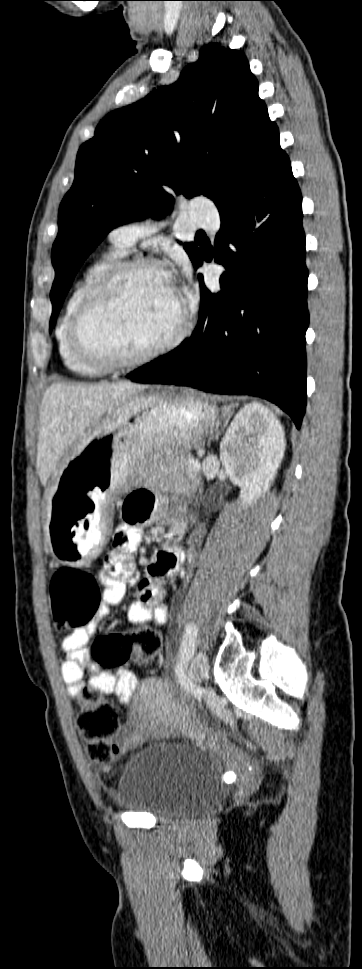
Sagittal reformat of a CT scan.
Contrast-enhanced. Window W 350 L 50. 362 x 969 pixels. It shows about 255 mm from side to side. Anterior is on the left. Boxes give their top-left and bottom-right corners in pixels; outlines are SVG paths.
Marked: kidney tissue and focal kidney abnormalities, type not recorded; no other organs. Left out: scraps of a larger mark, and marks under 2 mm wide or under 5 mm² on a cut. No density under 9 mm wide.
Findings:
Left kidney tissue: outline M251 403H261L279 418L280 424L283 427V431L285 434L286 443L285 454L281 460L280 467L277 473L268 485L266 492L254 505L250 506L242 501V490L239 487L235 486L229 480L221 459L220 448L225 433L234 418L245 405H249Z.
The left kidney shows no marked lesion here.